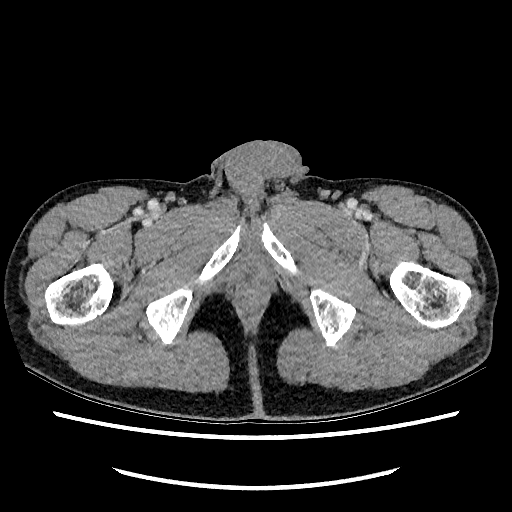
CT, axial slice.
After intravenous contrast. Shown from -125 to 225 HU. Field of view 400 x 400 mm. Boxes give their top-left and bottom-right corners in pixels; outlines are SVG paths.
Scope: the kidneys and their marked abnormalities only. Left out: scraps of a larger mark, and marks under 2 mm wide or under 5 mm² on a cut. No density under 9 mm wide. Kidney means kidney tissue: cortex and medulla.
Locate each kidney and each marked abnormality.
The slice lies below the level of the kidneys, by about 24 cm; no kidney tissue is cut.